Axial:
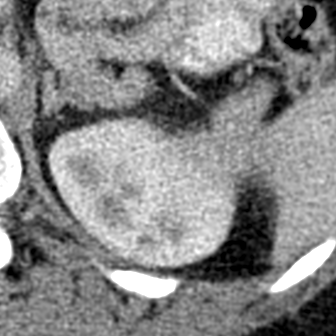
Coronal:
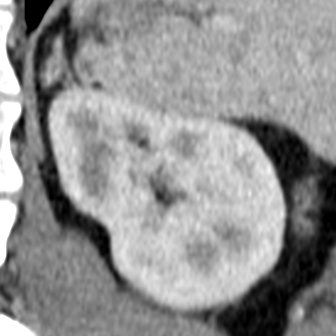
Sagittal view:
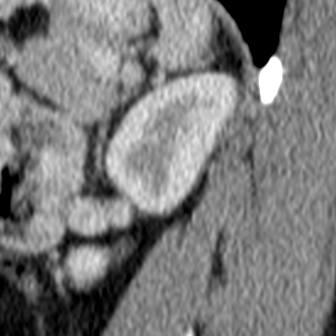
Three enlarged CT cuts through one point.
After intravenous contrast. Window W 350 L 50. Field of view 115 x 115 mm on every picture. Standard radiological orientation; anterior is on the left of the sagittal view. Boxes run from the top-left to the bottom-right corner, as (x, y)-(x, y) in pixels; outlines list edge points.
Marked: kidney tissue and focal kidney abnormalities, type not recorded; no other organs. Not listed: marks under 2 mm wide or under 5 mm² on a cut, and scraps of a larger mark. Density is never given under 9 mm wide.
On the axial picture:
The left renal parenchyma is at (45, 118)-(234, 271); the slice crosses its upper pole.
The left kidney shows no marked focal abnormality here.
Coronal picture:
Left kidney tissue: (45, 84)-(288, 313).
No focal abnormality is marked in the left kidney on this image.
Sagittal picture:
Left kidney tissue: in two parts, outline (83, 246) (93, 246) (104, 255) (104, 268) (97, 277) (88, 283) (80, 285) (72, 277) (72, 273) (68, 269) (68, 263) (71, 260) (73, 254) and outline (198, 73) (218, 73) (226, 75) (234, 84) (234, 107) (226, 121) (220, 127) (214, 150) (203, 166) (197, 183) (191, 189) (182, 204) (177, 206) (172, 212) (163, 215) (140, 213) (119, 194) (112, 185) (109, 177) (108, 157) (113, 138) (119, 132) (129, 113) (141, 100) (146, 99) (151, 92) (159, 90) (169, 83) (178, 81) (188, 75).
The left kidney shows no marked focal abnormality here.